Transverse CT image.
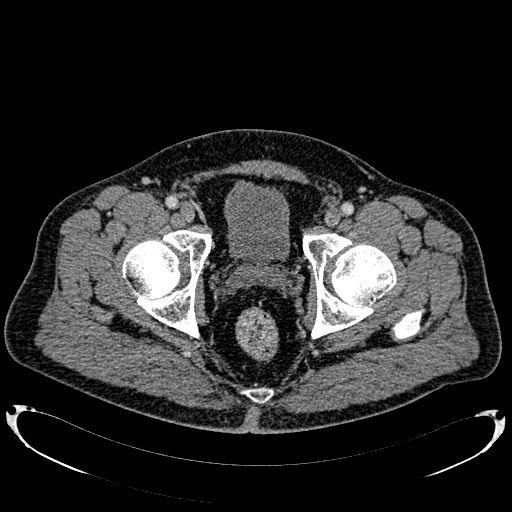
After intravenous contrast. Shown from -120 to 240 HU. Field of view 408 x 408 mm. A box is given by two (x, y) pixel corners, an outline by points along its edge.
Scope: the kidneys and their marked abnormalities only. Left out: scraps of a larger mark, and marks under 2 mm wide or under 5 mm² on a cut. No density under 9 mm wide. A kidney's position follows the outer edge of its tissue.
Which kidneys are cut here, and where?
The slice lies below the level of the kidneys, by about 14 cm; no kidney tissue is cut.
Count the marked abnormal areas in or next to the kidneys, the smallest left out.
None.